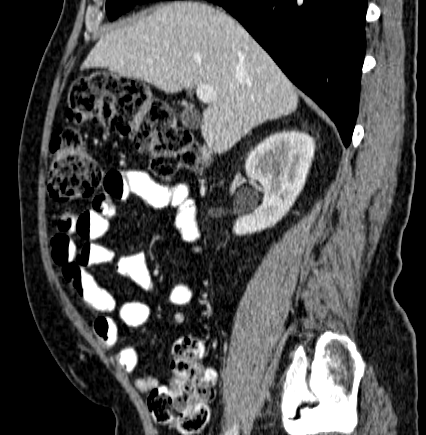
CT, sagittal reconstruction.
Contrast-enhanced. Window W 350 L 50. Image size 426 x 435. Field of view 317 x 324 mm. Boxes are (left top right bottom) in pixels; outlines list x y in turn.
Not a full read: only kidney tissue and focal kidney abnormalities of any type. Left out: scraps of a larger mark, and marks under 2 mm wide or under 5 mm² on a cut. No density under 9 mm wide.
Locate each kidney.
The right renal parenchyma is at (233 129 317 236).
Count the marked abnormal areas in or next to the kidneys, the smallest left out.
None.
No lesion is recorded in the right kidney on this cut.